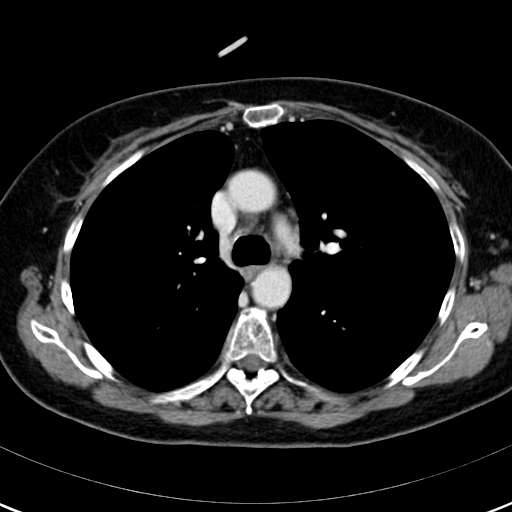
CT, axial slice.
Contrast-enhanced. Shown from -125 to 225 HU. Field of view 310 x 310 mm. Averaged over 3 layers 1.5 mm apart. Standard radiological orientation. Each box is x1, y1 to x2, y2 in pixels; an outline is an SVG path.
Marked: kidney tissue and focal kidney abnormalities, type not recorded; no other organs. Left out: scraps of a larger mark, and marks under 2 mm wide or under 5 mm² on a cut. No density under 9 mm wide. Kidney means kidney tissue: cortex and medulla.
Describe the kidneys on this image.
No kidney is on this slice, which lies roughly 15 cm above the level of the kidneys.